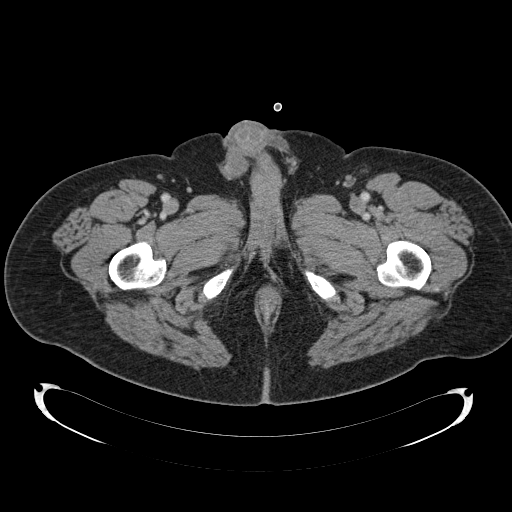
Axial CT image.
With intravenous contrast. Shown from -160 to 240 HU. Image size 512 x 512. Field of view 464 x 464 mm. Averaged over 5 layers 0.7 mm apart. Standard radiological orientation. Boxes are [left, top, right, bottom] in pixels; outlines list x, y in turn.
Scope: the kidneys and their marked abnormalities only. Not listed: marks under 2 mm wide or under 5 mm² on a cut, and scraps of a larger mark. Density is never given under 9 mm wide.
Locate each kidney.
The slice lies below the level of the kidneys, by about 26 cm; no kidney tissue is cut.
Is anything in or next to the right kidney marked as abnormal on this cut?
No.
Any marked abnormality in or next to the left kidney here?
No.